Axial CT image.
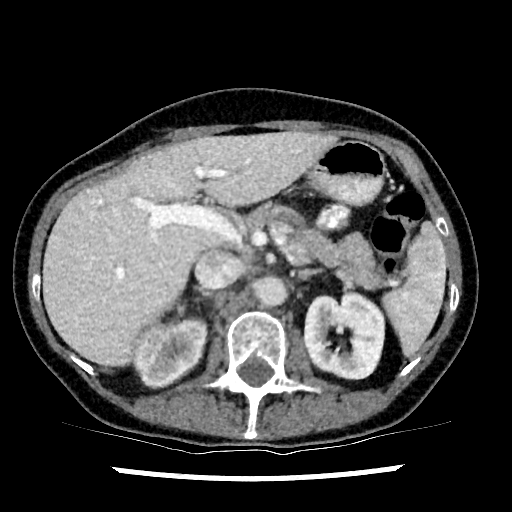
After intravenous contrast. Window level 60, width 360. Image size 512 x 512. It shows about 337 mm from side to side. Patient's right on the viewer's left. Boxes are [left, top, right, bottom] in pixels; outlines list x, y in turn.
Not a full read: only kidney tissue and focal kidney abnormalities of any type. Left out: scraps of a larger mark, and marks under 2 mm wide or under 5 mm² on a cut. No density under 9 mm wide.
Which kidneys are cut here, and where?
Right kidney tissue: outline [182, 322, 201, 322, 207, 327, 207, 342, 205, 343, 204, 352, 202, 353, 202, 359, 199, 361, 198, 365, 191, 369, 187, 374, 183, 375, 175, 383, 164, 387, 147, 386, 141, 380, 140, 373, 138, 372, 137, 367, 135, 366, 135, 354, 137, 353, 137, 346, 140, 344, 144, 334, 147, 331, 151, 330, 152, 328, 174, 327, 175, 325, 181, 324]; the slice crosses its upper third. Left kidney tissue: outline [349, 293, 356, 293, 357, 295, 363, 296, 364, 298, 371, 301, 381, 311, 384, 318, 384, 345, 383, 351, 381, 352, 380, 362, 378, 363, 375, 371, 369, 377, 364, 378, 363, 380, 349, 380, 348, 378, 339, 377, 338, 375, 333, 374, 332, 372, 322, 371, 321, 369, 319, 369, 311, 359, 304, 338, 304, 326, 307, 323, 308, 310, 310, 309, 311, 304, 316, 299, 321, 296, 328, 296, 330, 298, 333, 298, 338, 304, 341, 305, 343, 296, 348, 295].
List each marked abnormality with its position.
No focal abnormality is recorded in either kidney on this cut.